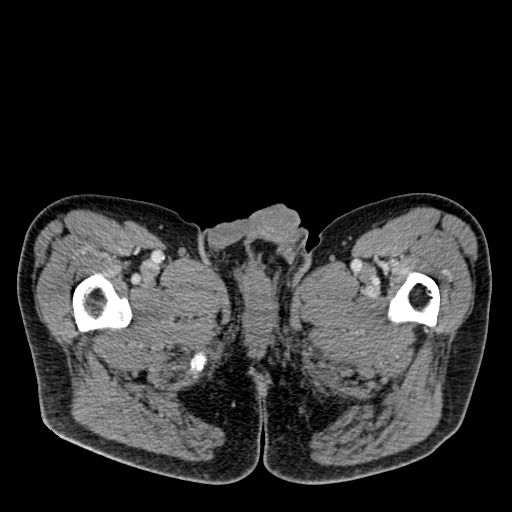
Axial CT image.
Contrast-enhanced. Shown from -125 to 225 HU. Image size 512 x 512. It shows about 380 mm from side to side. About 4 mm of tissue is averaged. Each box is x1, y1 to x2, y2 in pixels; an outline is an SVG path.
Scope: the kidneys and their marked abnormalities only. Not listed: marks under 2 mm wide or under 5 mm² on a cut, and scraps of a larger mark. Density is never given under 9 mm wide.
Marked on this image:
No kidney is on this slice, which lies roughly 24 cm below the level of the kidney.